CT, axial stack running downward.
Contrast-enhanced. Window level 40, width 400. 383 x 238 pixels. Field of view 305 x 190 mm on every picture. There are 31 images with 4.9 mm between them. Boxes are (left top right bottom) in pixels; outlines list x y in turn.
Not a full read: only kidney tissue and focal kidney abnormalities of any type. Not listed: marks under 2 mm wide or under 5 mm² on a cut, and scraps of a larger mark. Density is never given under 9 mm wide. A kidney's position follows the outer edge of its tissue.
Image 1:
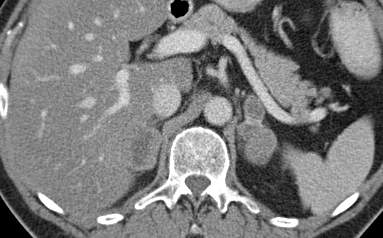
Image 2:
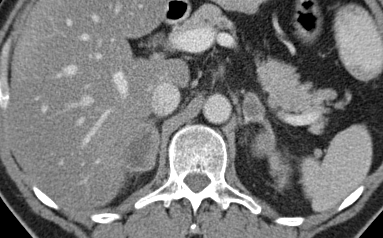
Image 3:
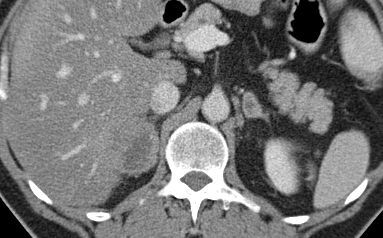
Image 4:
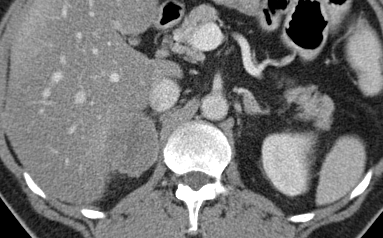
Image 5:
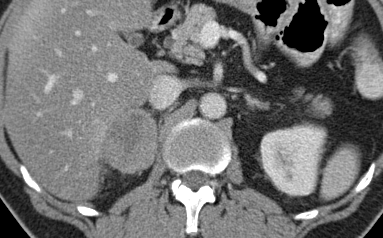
The left kidney comes into view on image 2. Image 2: left kidney (268 150 291 190). Images 1 to 5: no focal lesion recorded.
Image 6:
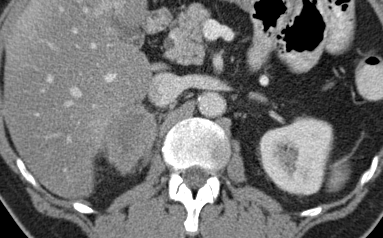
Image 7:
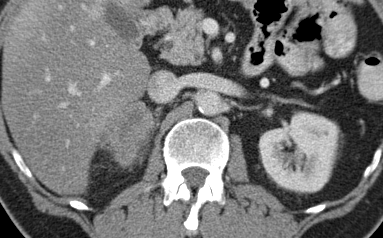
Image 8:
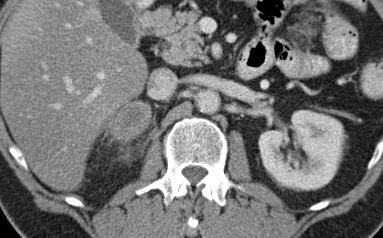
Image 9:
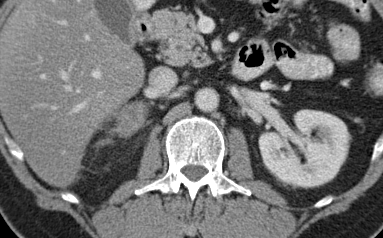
Image 9: left kidney (257 108 351 189). Images 6 to 9: no focal lesion recorded.
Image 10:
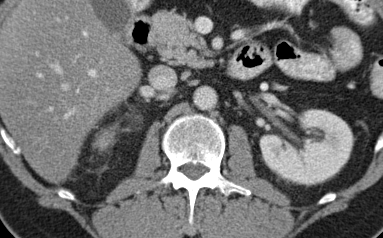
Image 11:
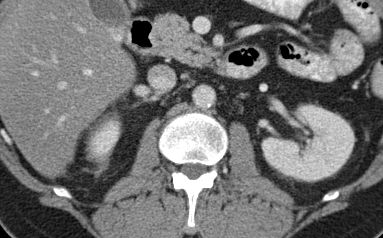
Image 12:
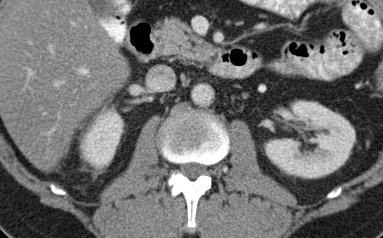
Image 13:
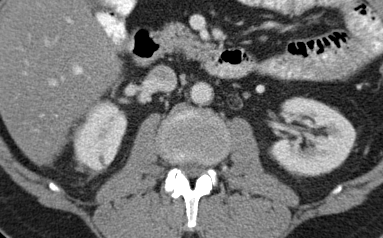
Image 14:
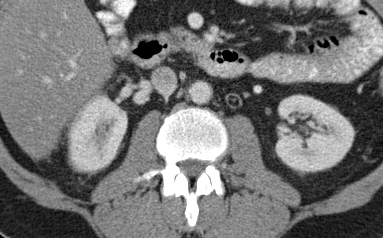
The right kidney comes into view on image 11. Image 10: left kidney (257 108 355 187). Images 10 to 14: no focal lesion recorded.
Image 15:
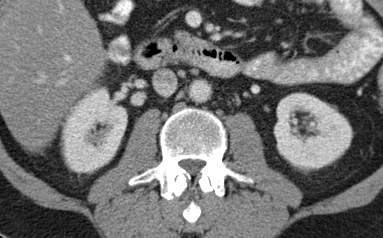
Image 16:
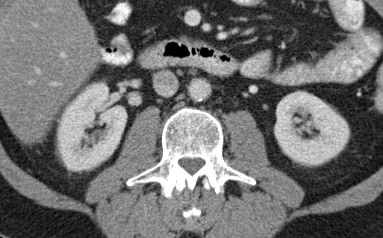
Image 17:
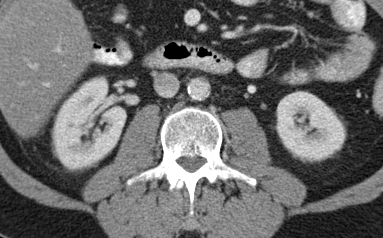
Image 16: right kidney (56 81 129 172) and left kidney (272 89 351 167). No focal lesion is marked on images 15 to 17.
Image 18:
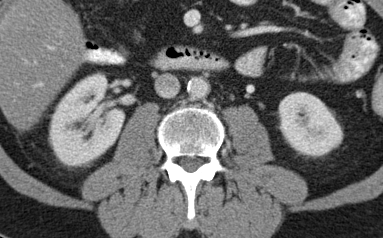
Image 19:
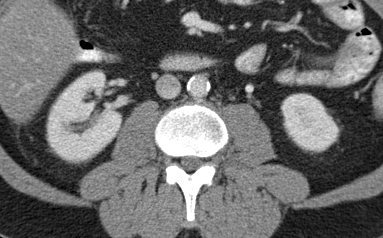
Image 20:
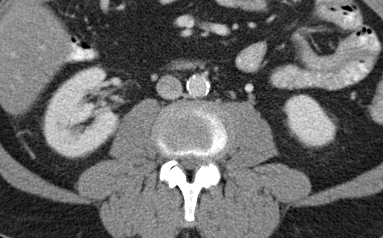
On image 18, right kidney (48 72 126 167) and left kidney (277 91 345 157). No focal lesion is marked on images 18 to 20.
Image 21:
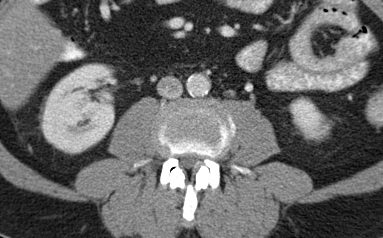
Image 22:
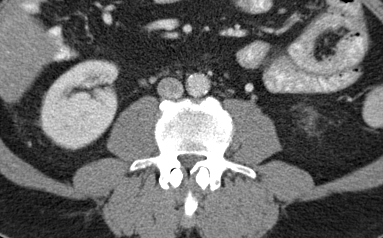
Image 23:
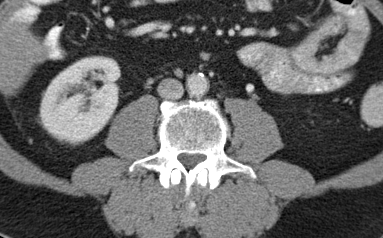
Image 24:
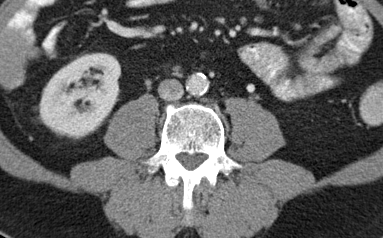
On image 21, right kidney (41 63 116 156) and left kidney (289 96 331 142). Images 21 to 24: no focal lesion recorded. The left kidney ends on image 21.
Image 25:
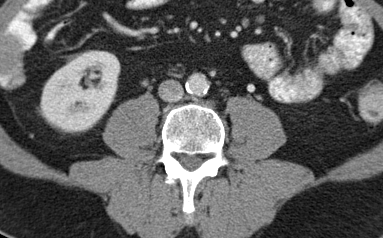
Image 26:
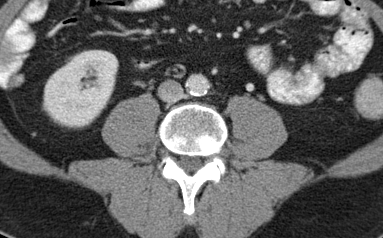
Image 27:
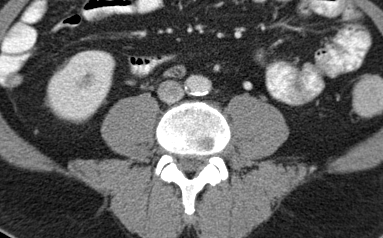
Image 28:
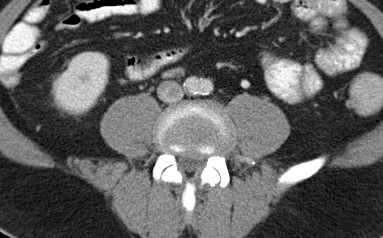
On image 26, right kidney (42 48 120 129). No focal lesion is marked on images 25 to 28.
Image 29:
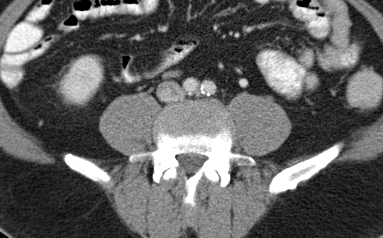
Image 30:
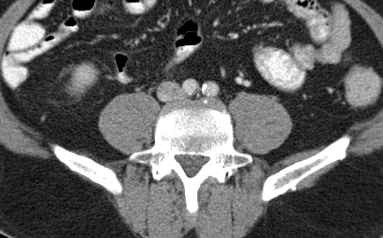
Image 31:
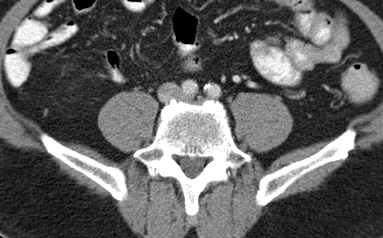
On image 29, right kidney (61 54 105 105). No focal lesion is marked on images 29 to 31. The right kidney ends on image 30.
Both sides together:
The right kidney measures about 12.5 cm from pole to pole (tissue volume about 200 mL), with no marked focal lesions.
The left kidney measures about 12 cm from pole to pole (tissue volume about 190 mL), with no marked focal lesions.